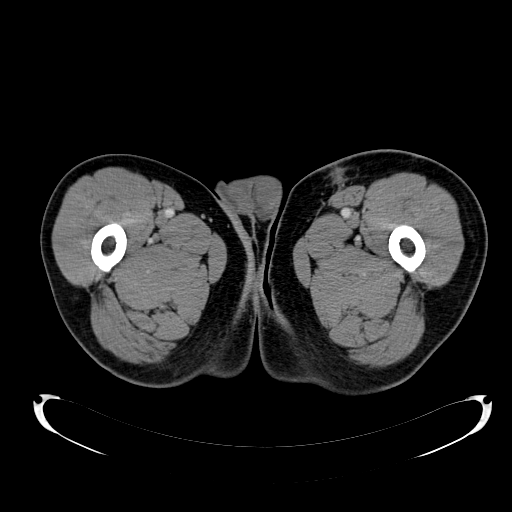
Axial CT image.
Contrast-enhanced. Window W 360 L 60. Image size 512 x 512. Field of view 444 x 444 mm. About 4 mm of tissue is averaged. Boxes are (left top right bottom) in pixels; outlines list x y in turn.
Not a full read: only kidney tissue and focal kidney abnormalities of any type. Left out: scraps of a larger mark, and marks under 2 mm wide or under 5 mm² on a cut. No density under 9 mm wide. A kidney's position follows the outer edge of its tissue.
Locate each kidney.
The slice lies below the level of the kidneys, by roughly 28 cm; no kidney tissue is cut.
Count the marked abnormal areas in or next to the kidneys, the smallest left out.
None.